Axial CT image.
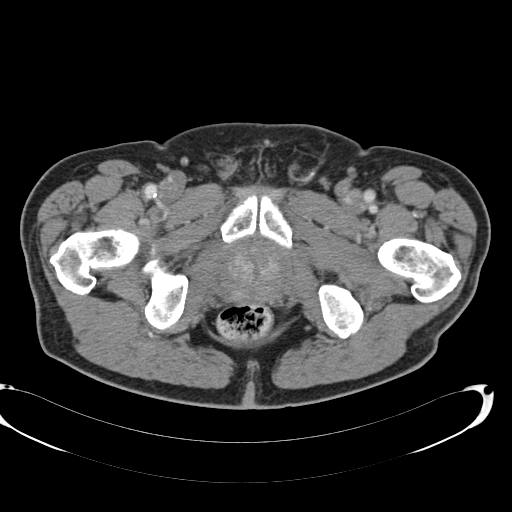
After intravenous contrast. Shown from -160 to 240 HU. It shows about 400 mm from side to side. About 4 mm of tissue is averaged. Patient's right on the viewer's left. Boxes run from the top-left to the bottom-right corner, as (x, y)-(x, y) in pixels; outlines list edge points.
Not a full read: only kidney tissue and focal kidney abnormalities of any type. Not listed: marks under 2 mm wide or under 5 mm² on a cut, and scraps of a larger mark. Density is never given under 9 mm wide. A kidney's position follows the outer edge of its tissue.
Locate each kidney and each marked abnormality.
No kidney is on this slice, which lies about 20 cm below the level of the kidney.